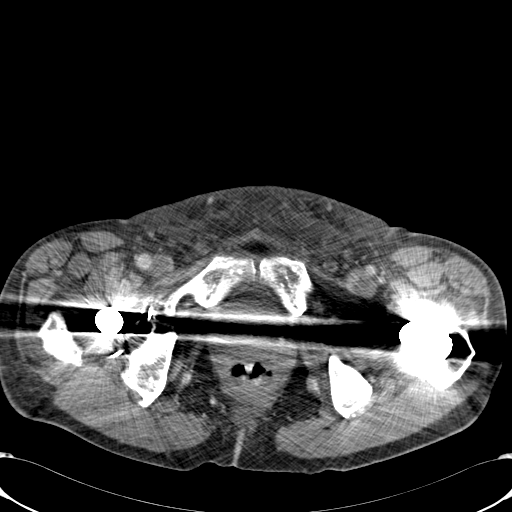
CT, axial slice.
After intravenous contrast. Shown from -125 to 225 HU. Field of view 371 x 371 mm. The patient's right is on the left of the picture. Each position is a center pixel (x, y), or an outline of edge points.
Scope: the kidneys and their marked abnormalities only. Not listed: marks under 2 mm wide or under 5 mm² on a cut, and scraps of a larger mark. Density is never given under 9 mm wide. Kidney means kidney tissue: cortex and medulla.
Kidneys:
The slice lies below the level of the kidneys, by about 18 cm; no kidney tissue is cut.